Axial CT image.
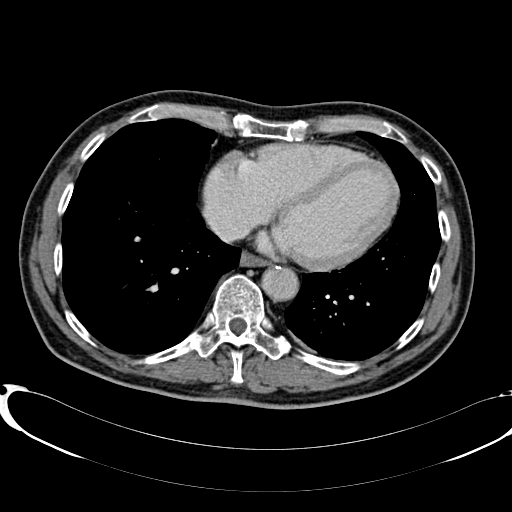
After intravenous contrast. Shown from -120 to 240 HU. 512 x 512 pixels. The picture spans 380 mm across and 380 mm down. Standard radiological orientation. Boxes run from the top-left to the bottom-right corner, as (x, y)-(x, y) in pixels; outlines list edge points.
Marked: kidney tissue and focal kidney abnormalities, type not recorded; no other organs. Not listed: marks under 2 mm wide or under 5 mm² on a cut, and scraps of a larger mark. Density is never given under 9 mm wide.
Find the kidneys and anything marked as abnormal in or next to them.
The slice lies above the level of the kidney, by about 12 cm; no kidney tissue is cut.